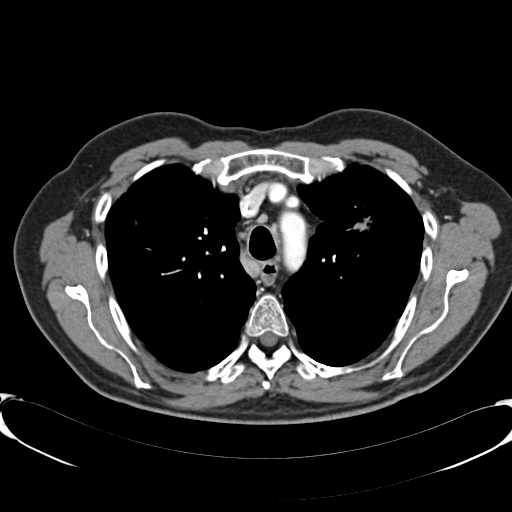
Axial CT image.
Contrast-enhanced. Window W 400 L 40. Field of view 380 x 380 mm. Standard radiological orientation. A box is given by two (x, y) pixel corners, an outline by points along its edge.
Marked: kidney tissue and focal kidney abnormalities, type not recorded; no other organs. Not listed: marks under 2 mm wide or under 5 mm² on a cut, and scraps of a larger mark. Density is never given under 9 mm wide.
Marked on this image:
This slice is about 23 cm above the level of the kidneys and shows no kidney.